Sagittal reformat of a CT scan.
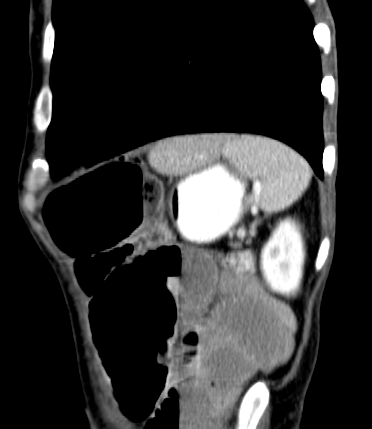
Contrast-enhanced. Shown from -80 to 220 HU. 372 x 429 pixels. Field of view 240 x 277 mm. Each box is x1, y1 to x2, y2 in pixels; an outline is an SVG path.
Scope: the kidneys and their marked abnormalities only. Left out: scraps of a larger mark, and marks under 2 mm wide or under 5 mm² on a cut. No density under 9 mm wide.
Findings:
Left kidney tissue: x1=260 y1=221 x2=305 y2=297.
No focal abnormality is marked in the left kidney on this image.